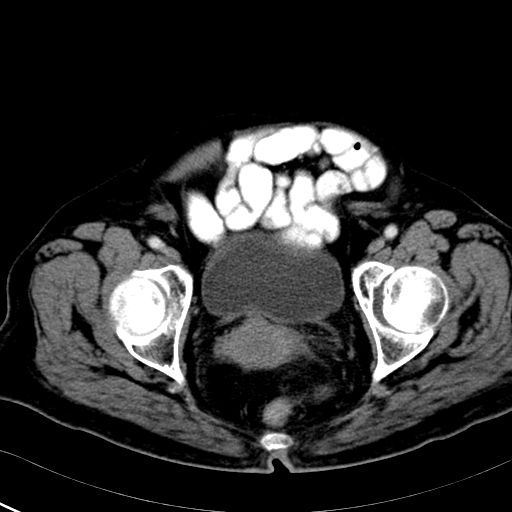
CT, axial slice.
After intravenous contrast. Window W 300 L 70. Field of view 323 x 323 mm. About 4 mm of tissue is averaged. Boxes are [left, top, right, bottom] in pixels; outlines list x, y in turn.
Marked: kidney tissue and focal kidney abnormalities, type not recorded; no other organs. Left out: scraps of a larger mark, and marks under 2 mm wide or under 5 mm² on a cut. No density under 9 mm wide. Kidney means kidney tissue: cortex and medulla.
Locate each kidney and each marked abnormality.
The slice lies below the level of the kidneys, by about 15 cm; no kidney tissue is cut.